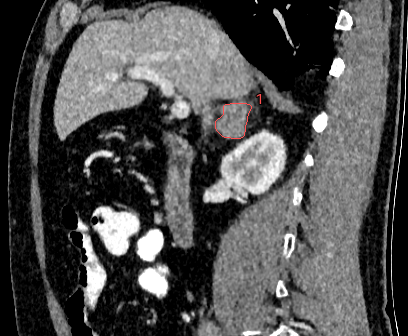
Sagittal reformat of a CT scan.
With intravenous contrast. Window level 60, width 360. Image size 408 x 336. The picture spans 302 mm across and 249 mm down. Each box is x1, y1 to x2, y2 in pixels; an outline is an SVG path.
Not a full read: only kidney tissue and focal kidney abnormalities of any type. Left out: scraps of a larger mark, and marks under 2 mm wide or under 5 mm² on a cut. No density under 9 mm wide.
Right kidney tissue: outline M258 132H269L281 139L284 144V165L280 175L273 184L266 191L254 194L242 188L241 186L225 179L222 176V163L232 151Z.
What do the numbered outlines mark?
1. Mass next to the right kidney, 2.9 x 2.5 cm, probably arising from the adrenal gland; mean about 75 HU, lower than the kidney tissue beside it (about 185 HU).